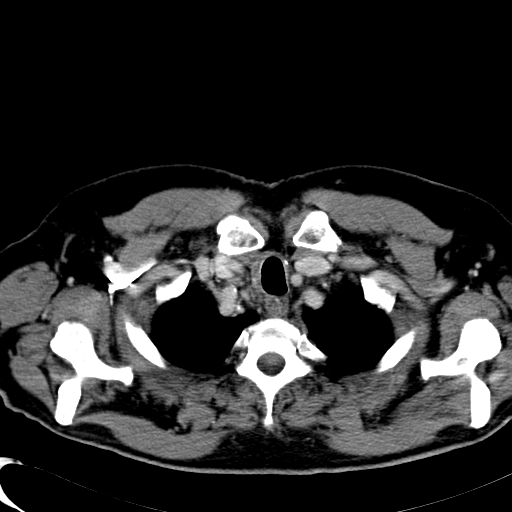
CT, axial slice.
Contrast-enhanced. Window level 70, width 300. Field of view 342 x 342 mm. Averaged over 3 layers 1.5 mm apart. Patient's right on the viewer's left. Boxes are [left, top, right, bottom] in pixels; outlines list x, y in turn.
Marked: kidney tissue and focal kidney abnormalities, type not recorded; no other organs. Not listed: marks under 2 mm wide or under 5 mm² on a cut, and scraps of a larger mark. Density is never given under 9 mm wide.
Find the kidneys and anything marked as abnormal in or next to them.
This slice is roughly 26 cm above the level of the kidneys and shows no kidney.